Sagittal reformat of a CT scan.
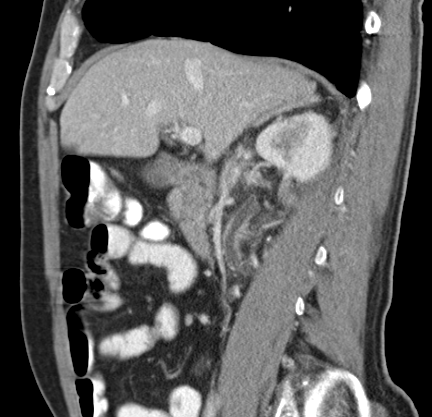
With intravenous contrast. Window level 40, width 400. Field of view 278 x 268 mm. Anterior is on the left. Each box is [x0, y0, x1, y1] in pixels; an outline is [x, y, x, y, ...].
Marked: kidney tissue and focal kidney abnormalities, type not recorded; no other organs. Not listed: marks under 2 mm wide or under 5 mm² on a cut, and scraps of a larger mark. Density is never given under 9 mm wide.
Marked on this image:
Right kidney tissue: outline [310, 113, 320, 116, 332, 126, 329, 139, 332, 154, 327, 164, 315, 176, 308, 180, 301, 180, 293, 177, 291, 179, 291, 184, 288, 187, 291, 190, 281, 190, 284, 175, 280, 170, 257, 152, 257, 139, 262, 131, 265, 130, 271, 124, 281, 119].
Right renal lesion, at [280, 190, 299, 205]; only its edge is cut here.